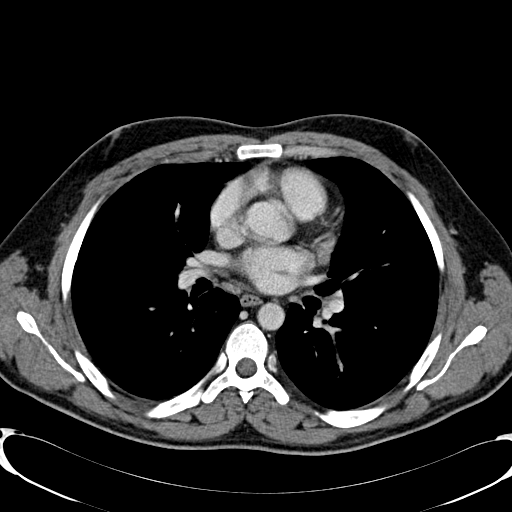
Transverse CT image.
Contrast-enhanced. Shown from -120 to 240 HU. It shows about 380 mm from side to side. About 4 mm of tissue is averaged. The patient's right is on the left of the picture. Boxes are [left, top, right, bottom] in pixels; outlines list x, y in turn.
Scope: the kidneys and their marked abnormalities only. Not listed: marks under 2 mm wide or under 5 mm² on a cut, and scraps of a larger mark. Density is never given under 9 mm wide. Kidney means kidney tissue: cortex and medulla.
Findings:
This slice is roughly 12 cm above the level of the kidneys and shows no kidney.